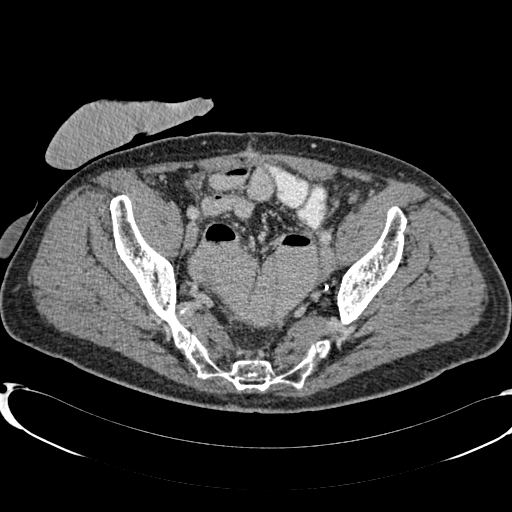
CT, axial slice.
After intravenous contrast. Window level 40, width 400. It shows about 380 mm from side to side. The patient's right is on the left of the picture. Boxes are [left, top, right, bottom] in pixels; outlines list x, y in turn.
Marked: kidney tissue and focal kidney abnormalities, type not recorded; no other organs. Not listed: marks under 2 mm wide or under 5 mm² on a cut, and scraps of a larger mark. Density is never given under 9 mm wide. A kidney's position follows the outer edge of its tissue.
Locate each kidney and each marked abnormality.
The slice lies below the level of the kidney, by roughly 9 cm; no kidney tissue is cut.